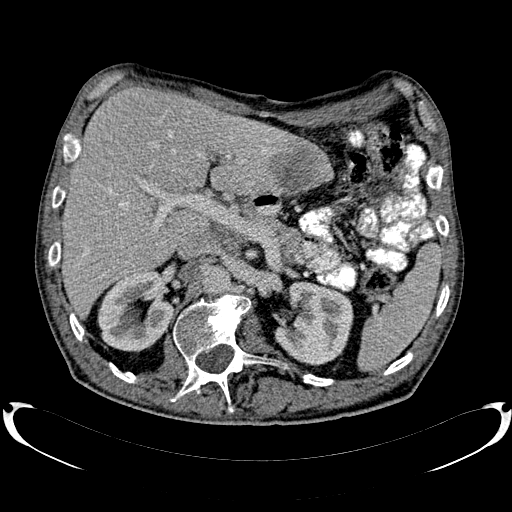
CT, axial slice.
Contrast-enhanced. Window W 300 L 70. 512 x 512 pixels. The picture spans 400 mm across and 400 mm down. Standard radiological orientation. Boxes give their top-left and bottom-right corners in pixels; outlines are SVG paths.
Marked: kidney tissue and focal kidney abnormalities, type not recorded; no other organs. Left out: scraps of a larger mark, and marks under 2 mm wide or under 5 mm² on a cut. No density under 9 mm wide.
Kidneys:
Right kidney tissue: x1=97 y1=268 x2=175 y2=353. Left kidney tissue: x1=273 y1=280 x2=355 y2=367, at the level of its middle third.
No focal abnormality is marked in either kidney on this image.